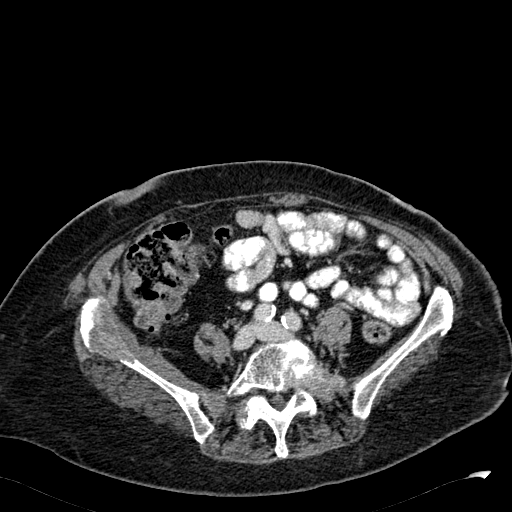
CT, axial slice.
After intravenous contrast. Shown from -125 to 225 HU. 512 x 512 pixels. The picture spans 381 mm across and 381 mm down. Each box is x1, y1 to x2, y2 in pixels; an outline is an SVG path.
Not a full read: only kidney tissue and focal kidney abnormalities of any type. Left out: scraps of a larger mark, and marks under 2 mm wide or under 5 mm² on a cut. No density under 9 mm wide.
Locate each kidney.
The slice lies below the level of the kidneys, by roughly 3 cm; no kidney tissue is cut.
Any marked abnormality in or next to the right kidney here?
No.
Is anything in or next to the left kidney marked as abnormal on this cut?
No.